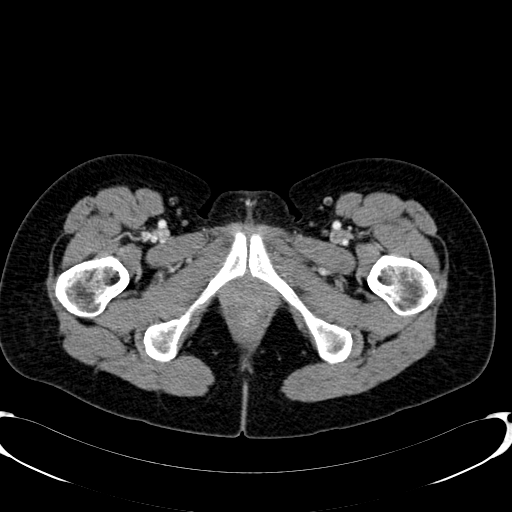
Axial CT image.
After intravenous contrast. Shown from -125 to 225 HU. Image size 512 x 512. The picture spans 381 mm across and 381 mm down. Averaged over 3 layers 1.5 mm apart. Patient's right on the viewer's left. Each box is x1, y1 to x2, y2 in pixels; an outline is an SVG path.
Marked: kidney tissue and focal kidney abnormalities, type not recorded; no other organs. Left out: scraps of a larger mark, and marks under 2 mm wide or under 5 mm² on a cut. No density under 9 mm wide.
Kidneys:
No kidney is on this slice, which lies about 22 cm below the level of the kidneys.